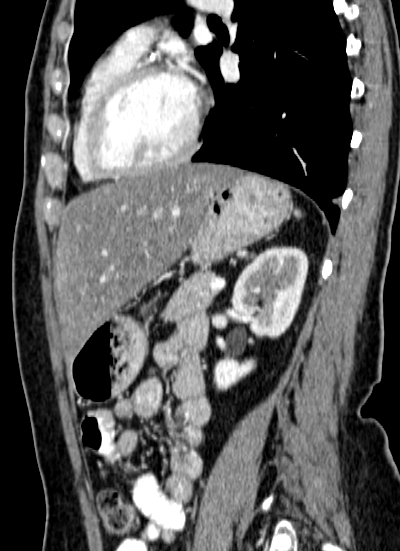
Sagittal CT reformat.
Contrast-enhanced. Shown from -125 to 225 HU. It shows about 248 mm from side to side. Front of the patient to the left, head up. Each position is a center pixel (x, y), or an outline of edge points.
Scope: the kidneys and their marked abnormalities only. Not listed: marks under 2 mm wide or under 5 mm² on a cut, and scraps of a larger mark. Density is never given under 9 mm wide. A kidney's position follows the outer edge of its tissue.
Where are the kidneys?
Left kidney tissue: in two parts, outline (223, 360) (233, 360) (235, 362) (239, 362) (242, 367) (245, 362) (253, 363) (250, 366) (250, 369) (246, 370) (245, 373) (241, 375) (236, 381) (233, 382) (231, 386) (227, 387) (225, 391) (219, 391) (216, 388) (215, 384) (215, 368) (217, 363) (221, 362) and outline (276, 246) (294, 246) (303, 252) (308, 261) (306, 278) (304, 281) (299, 304) (294, 315) (294, 318) (285, 330) (285, 332) (279, 336) (256, 336) (254, 334) (254, 330) (249, 327) (256, 320) (258, 316) (256, 314) (244, 314) (236, 309) (232, 304) (234, 287) (236, 281) (243, 271) (256, 258) (262, 254) (266, 249) (272, 249).
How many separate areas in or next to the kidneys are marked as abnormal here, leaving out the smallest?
None.
No focal abnormality is marked in the left kidney on this image.